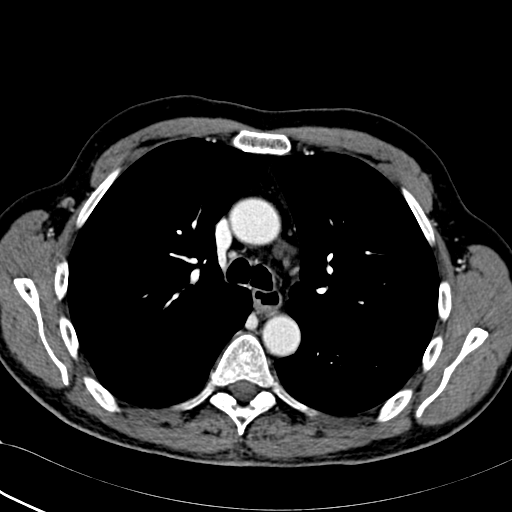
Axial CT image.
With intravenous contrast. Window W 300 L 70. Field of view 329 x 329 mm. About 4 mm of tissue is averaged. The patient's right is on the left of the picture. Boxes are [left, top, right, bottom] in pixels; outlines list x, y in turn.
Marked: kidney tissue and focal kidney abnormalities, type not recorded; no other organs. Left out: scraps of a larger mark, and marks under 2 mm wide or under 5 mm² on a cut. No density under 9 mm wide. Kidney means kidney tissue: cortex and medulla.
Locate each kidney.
This slice is roughly 18 cm above the level of the kidney and shows no kidney.
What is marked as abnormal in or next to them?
None.